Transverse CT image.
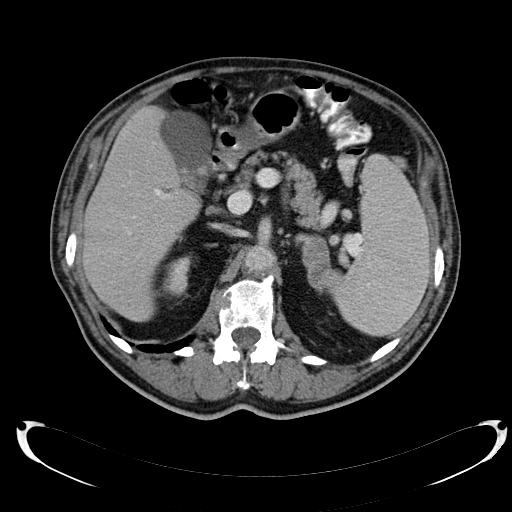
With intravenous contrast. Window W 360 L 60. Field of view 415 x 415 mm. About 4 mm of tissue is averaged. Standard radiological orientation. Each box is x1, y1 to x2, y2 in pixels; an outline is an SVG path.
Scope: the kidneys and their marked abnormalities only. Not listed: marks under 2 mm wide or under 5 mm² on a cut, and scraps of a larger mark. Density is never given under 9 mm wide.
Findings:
Right kidney x1=165 y1=254 x2=192 y2=299, cut through its upper pole. The left kidney is not seen on this cut.